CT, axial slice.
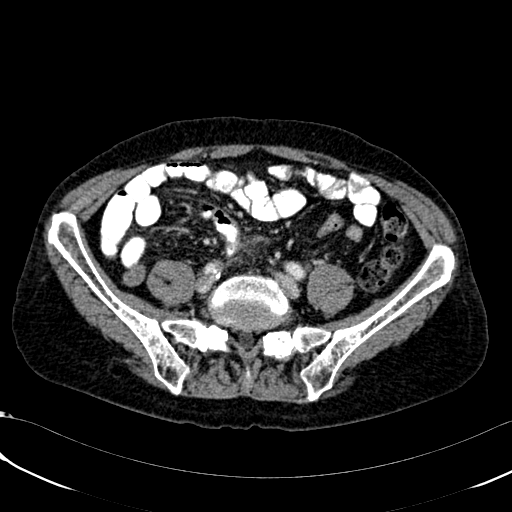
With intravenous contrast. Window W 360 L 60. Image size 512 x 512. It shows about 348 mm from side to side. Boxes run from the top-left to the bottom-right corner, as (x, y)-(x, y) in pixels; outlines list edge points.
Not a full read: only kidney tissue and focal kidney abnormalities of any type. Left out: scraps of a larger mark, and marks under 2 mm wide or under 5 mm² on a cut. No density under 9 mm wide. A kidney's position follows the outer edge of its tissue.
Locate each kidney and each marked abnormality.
This slice is about 4 cm below the level of the kidneys and shows no kidney.